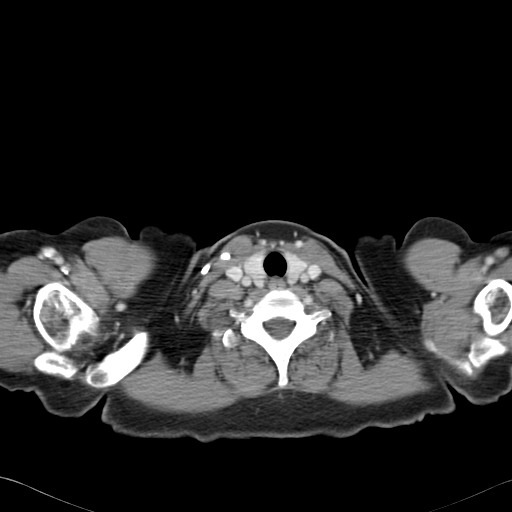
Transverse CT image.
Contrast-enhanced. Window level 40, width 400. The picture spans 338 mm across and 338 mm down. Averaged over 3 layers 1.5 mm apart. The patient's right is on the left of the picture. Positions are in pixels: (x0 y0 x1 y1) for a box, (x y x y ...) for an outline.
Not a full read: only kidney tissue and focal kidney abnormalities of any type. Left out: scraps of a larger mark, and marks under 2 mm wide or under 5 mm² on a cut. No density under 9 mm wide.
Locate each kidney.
No kidney is on this slice, which lies about 24 cm above the level of the kidneys.
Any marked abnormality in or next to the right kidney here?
No.
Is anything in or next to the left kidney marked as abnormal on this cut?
No.